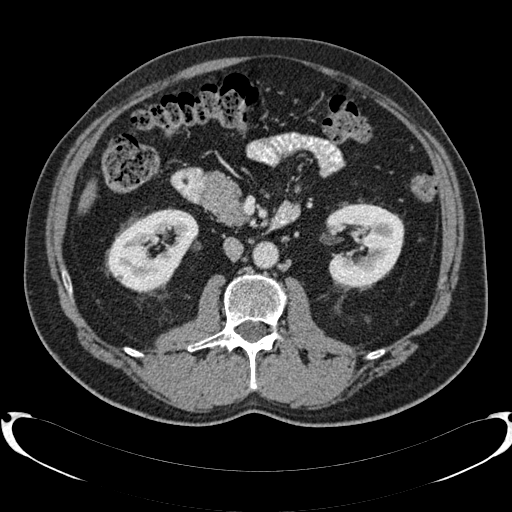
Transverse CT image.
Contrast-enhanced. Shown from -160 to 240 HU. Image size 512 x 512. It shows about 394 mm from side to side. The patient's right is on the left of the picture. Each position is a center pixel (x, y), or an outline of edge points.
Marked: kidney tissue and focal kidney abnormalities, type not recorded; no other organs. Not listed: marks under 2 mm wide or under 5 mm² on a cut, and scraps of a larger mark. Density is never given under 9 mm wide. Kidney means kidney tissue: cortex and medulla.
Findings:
Right kidney tissue: outline (162, 210) (180, 210) (189, 214) (196, 221) (199, 234) (168, 282) (148, 291) (135, 291) (121, 282) (123, 278) (122, 275) (118, 275) (115, 277) (110, 270) (109, 254) (111, 247) (123, 231) (154, 212). Left kidney tissue: outline (358, 204) (368, 204) (371, 206) (379, 207) (380, 209) (384, 210) (384, 212) (387, 212) (395, 218) (397, 218) (404, 226) (403, 243) (401, 245) (401, 251) (396, 263) (379, 280) (363, 286) (354, 286) (344, 282) (333, 277) (330, 272) (330, 263) (339, 257) (340, 254) (343, 258) (349, 260) (360, 260) (369, 255) (369, 248) (366, 243) (369, 230) (368, 226) (362, 223) (342, 224) (341, 229) (339, 225) (335, 228) (330, 228) (328, 226) (328, 220) (334, 213) (344, 208); the slice crosses its middle third.
0.5 x 0.5 cm focal abnormality of the right kidney, posterolateral part, at center (119, 278).
The left kidney shows no marked focal abnormality here.